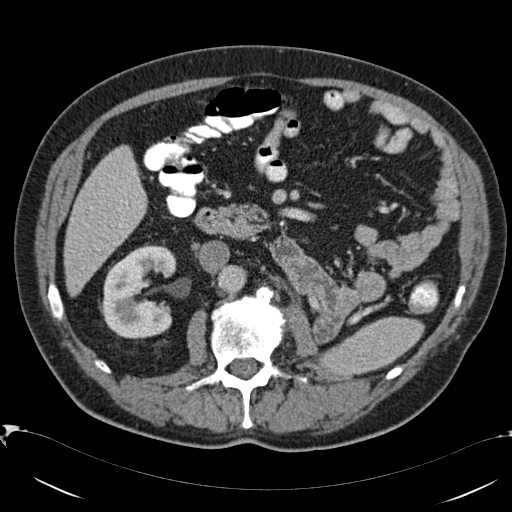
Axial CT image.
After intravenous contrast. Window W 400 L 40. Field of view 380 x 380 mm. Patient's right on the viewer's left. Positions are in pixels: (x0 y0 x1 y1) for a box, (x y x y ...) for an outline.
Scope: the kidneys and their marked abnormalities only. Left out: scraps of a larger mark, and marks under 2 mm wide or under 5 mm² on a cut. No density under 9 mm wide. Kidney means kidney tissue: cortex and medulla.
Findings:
Right kidney (100 245 177 342). There is no left kidney.
The right kidney shows no marked focal abnormality here.